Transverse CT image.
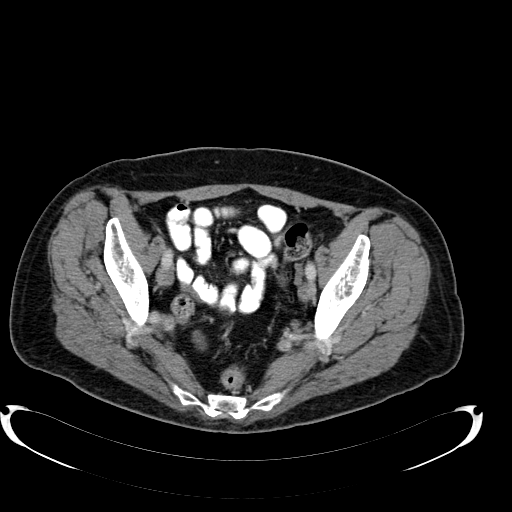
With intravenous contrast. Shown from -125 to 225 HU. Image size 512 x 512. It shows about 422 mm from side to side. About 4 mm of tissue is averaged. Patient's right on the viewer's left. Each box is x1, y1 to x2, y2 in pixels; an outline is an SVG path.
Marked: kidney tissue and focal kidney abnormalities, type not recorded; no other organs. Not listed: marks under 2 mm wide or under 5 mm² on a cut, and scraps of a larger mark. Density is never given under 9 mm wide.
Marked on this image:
No kidney is on this slice, which lies roughly 13 cm below the level of the kidneys.